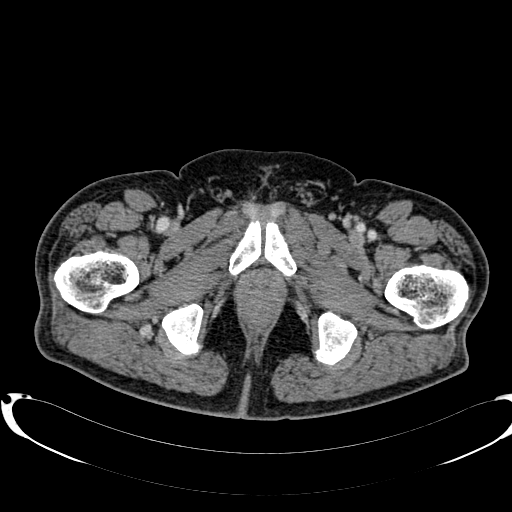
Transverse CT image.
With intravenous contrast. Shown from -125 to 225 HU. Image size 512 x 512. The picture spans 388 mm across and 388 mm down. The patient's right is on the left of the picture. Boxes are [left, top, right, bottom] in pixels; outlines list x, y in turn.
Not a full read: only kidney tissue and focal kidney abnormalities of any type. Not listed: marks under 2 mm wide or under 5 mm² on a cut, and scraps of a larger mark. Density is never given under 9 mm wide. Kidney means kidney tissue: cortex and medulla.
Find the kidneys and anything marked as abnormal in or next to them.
This slice is about 19 cm below the level of the kidneys and shows no kidney.